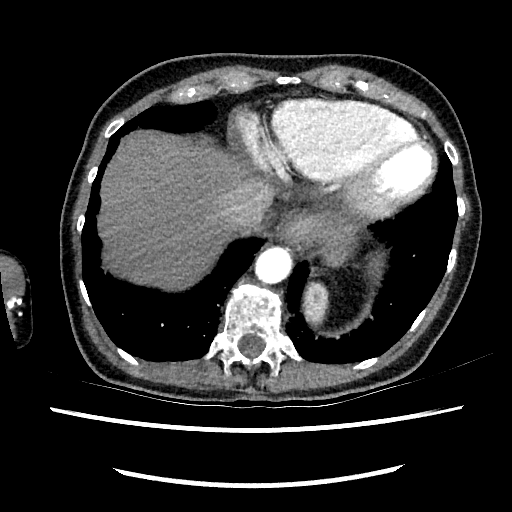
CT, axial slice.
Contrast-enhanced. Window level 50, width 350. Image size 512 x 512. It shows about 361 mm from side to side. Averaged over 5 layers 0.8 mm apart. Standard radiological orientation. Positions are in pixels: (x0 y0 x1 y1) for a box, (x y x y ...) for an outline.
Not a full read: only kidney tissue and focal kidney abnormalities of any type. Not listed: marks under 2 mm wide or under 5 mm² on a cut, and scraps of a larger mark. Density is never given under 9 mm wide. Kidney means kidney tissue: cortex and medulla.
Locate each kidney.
The right kidney is not seen on this cut. Left kidney (303 282 329 325); the slice crosses its upper pole.
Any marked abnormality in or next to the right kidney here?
No.
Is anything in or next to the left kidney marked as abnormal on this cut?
No. No focal abnormality is marked in the left kidney on this image.